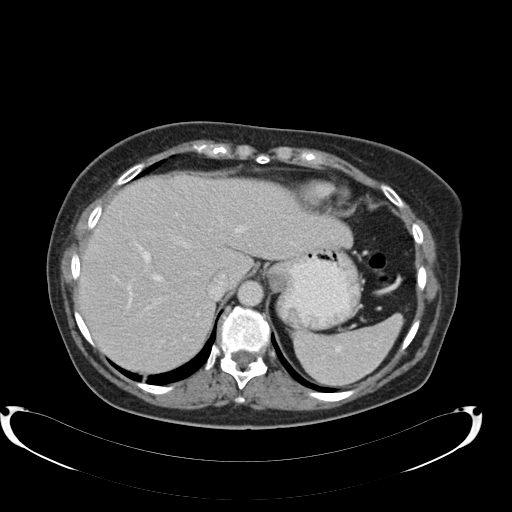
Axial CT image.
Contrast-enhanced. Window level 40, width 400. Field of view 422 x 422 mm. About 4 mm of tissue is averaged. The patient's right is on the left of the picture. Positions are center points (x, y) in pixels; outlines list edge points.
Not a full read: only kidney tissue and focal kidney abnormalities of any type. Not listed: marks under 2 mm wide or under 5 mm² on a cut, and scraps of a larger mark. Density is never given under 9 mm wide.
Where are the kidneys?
This slice is roughly 3 cm above the level of the kidneys and shows no kidney.
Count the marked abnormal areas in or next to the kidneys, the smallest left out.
None.